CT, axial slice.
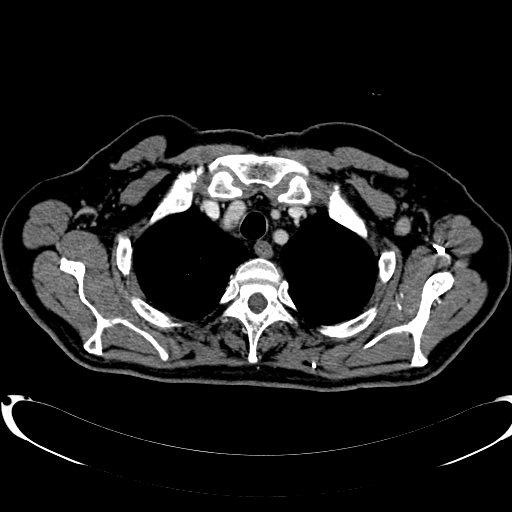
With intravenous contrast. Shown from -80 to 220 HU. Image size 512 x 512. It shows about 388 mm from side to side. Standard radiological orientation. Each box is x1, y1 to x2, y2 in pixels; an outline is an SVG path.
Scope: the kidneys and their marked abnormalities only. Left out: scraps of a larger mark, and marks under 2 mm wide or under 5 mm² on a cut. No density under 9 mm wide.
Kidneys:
The slice lies above the level of the kidneys, by roughly 26 cm; no kidney tissue is cut.